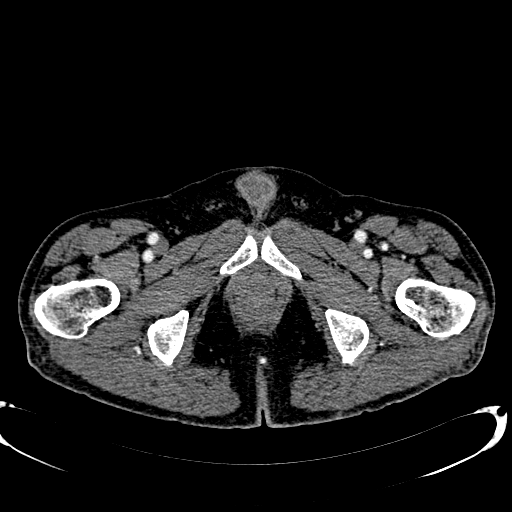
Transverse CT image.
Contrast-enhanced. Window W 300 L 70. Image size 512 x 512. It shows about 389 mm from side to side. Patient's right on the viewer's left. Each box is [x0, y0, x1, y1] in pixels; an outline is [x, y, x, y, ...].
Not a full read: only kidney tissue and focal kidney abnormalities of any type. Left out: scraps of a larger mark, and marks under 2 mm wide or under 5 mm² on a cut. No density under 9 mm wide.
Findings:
This slice is about 21 cm below the level of the kidney and shows no kidney.